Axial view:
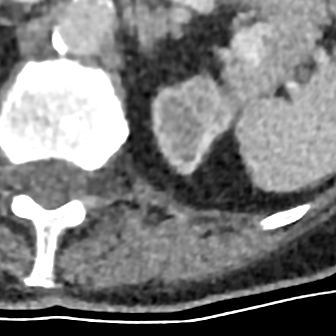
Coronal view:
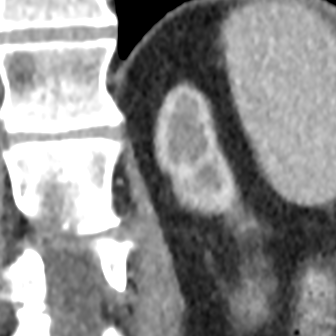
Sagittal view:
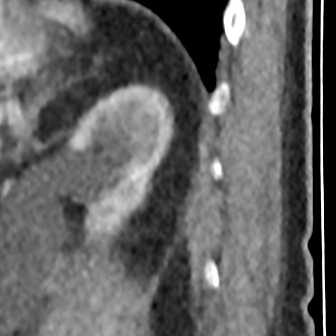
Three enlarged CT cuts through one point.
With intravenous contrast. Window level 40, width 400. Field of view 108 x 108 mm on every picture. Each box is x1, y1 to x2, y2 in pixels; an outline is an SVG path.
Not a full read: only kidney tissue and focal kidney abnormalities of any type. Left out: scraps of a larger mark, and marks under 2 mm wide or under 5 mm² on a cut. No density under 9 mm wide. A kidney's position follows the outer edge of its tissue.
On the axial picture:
Left kidney tissue: x1=150 y1=74 x2=235 y2=177, cut through its upper third.
No focal abnormality is marked in the left kidney on this image.
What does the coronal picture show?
Left kidney tissue: x1=151 y1=78 x2=237 y2=214.
No focal abnormality is marked in the left kidney on this image.
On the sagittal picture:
Left kidney x1=67 y1=81 x2=176 y2=234.
No focal abnormality is marked in the left kidney on this image.